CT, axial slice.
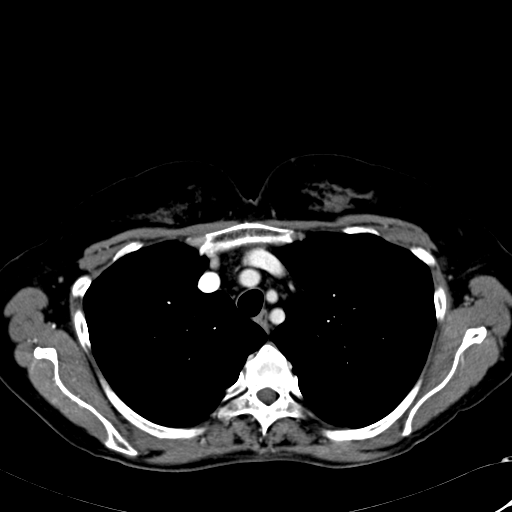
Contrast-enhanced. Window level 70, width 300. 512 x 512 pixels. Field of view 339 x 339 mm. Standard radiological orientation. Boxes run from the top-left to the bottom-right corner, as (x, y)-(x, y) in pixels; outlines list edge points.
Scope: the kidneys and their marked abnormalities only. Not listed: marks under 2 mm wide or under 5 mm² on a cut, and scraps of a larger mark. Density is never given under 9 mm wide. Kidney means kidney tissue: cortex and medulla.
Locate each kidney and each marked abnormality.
This slice is roughly 21 cm above the level of the kidney and shows no kidney.